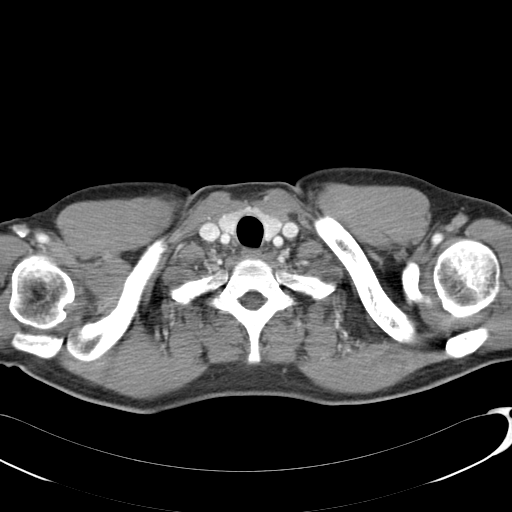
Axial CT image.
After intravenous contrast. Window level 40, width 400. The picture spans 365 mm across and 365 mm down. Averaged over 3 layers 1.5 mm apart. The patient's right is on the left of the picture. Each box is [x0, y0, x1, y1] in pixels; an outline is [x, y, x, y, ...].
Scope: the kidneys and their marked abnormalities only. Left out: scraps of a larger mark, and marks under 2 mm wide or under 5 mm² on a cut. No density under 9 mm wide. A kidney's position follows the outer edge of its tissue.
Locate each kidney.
This slice is about 29 cm above the level of the kidneys and shows no kidney.
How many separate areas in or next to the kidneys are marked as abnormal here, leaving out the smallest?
None.